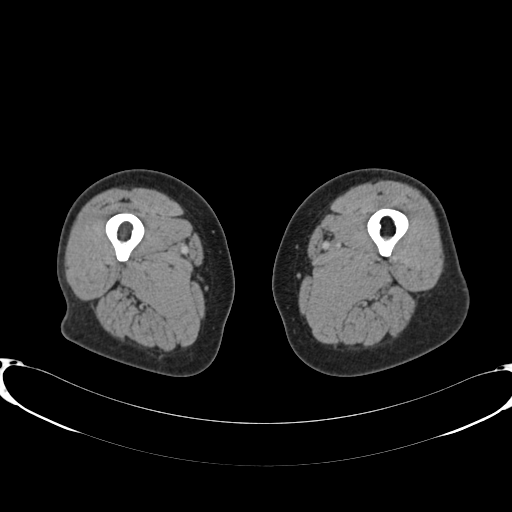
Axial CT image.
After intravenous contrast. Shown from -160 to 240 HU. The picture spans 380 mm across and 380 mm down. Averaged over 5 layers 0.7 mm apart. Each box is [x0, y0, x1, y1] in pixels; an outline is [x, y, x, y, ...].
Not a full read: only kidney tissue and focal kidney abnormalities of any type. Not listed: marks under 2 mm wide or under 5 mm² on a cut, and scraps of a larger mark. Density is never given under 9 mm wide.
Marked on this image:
No kidney is on this slice, which lies roughly 34 cm below the level of the kidneys.